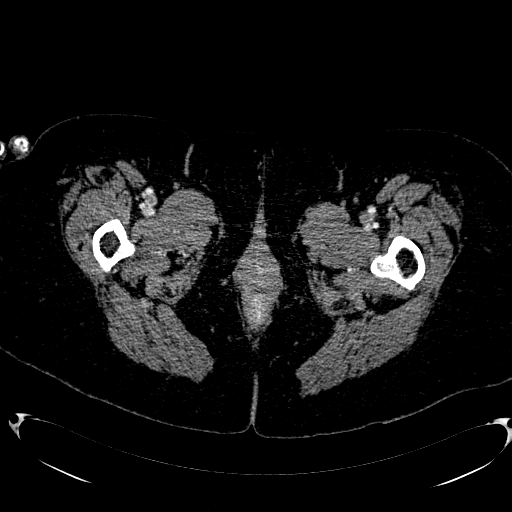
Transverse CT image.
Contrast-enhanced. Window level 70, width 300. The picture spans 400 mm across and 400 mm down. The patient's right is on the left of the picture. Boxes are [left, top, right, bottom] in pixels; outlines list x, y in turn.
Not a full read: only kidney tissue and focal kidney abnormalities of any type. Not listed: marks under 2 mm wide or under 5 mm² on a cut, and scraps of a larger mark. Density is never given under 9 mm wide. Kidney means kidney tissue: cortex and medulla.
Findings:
The slice lies below the level of the kidneys, by about 20 cm; no kidney tissue is cut.